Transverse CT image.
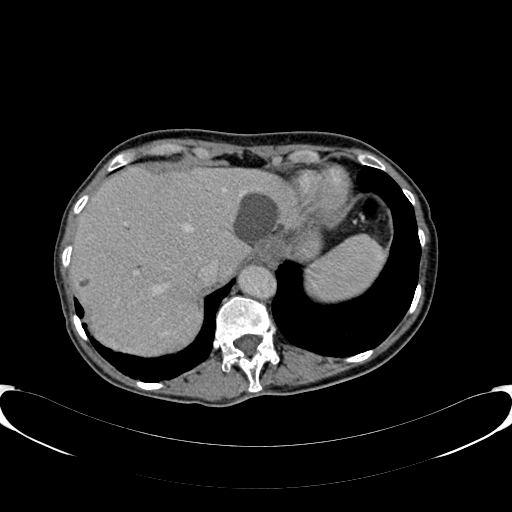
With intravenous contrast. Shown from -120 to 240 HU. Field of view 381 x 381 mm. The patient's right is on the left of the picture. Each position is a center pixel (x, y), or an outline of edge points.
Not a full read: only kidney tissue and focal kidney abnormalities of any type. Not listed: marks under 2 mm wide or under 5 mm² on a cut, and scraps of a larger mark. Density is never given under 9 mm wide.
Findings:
No kidney is on this slice, which lies less than 3 cm above the level of the kidneys.